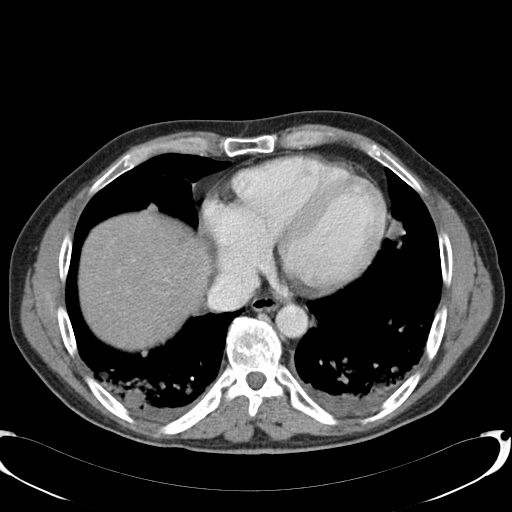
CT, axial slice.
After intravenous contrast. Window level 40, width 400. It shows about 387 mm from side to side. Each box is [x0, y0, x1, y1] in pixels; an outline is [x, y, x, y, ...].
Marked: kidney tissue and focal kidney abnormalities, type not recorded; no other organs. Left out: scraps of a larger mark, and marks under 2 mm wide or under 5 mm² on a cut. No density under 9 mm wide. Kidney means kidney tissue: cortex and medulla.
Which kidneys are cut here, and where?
This slice is about 7 cm above the level of the kidney and shows no kidney.
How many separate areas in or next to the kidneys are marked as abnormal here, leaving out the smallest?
None.